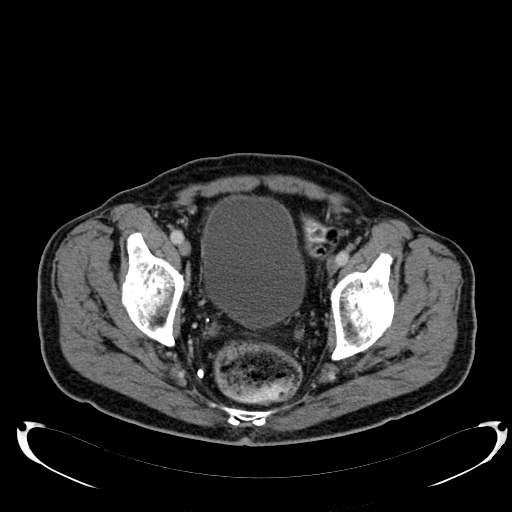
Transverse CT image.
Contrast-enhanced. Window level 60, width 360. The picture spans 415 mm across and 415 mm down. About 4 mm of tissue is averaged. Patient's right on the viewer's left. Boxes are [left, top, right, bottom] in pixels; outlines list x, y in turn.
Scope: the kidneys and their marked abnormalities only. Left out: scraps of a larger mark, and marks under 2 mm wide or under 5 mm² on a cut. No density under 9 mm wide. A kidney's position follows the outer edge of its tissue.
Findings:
This slice is roughly 13 cm below the level of the kidneys and shows no kidney.